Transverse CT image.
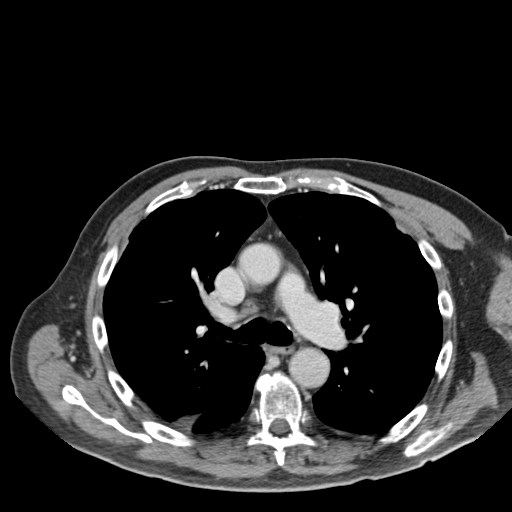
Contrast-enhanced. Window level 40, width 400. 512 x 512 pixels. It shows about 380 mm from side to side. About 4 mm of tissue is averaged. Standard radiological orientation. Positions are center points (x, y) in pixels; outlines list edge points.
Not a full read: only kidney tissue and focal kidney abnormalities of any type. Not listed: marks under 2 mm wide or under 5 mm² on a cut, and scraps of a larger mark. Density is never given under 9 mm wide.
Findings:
No kidney is on this slice, which lies about 17 cm above the level of the kidney.